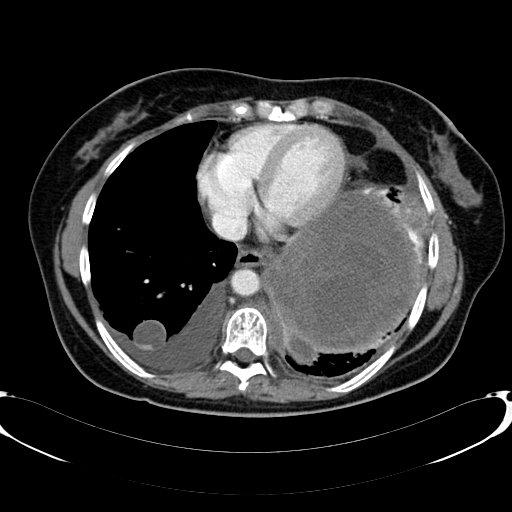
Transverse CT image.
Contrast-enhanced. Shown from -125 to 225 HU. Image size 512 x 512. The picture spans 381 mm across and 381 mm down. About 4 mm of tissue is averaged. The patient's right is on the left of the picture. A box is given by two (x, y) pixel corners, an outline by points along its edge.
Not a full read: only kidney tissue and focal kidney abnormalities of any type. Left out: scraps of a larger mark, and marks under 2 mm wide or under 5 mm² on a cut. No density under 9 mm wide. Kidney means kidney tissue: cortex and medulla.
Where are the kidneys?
No kidney is on this slice, which lies about 6 cm above the level of the kidneys.
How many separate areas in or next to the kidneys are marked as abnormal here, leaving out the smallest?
None.